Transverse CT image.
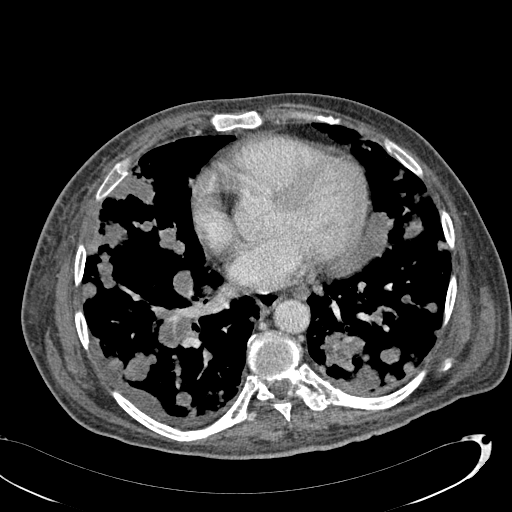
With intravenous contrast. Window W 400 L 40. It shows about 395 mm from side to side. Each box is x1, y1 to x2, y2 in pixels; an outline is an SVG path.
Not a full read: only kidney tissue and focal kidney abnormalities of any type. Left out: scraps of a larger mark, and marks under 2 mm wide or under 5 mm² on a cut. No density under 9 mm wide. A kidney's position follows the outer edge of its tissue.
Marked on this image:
The slice lies above the level of the kidneys, by about 9 cm; no kidney tissue is cut.